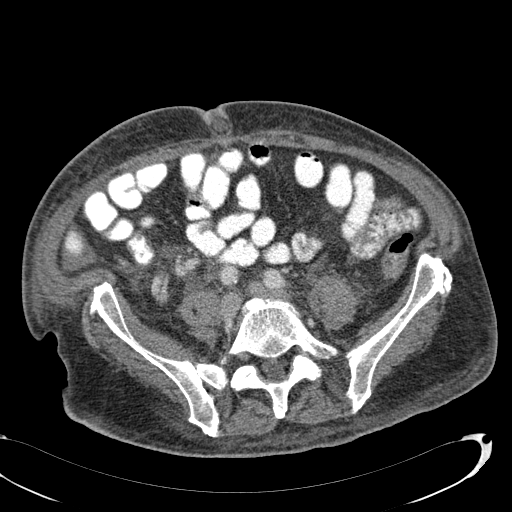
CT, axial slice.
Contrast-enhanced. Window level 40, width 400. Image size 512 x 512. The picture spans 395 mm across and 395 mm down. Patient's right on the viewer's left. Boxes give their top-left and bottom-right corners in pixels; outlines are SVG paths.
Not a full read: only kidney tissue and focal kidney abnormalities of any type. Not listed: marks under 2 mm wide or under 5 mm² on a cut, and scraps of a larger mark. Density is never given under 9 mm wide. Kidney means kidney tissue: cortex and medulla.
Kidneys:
This slice is less than 3 cm below the level of the kidneys and shows no kidney.